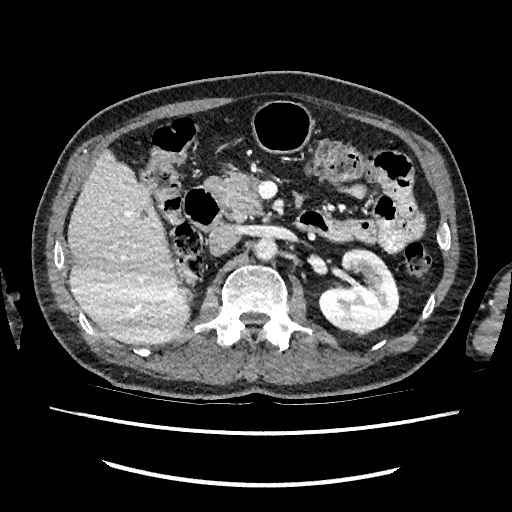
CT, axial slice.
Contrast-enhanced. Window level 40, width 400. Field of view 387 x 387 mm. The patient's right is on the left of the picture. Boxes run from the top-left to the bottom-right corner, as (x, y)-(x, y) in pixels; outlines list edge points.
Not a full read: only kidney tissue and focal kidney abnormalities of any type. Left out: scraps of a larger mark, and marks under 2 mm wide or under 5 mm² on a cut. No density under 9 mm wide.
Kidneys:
There is no right kidney. The left renal parenchyma is at (317, 248)-(401, 335); the slice crosses its middle third.
The left kidney shows no marked focal lesion here.